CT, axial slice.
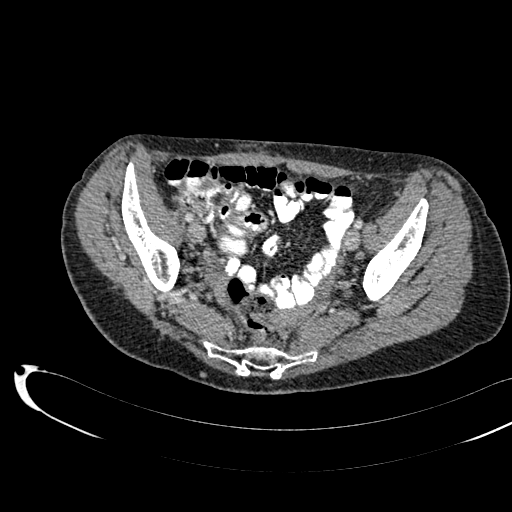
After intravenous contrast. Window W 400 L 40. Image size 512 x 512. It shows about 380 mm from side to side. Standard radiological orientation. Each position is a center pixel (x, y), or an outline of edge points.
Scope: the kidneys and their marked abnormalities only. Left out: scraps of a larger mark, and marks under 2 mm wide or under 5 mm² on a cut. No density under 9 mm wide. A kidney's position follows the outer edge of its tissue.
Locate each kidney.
This slice is about 14 cm below the level of the kidneys and shows no kidney.
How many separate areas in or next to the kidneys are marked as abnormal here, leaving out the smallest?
None.